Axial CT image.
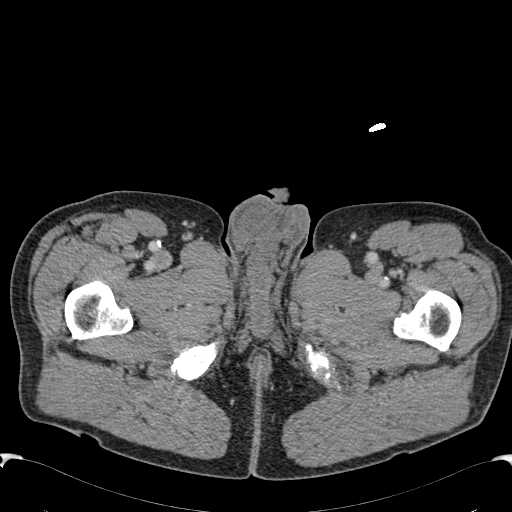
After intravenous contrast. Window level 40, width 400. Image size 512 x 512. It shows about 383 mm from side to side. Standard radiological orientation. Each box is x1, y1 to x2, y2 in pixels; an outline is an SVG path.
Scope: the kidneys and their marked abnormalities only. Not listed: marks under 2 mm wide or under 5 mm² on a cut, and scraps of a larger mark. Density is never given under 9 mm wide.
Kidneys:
The slice lies below the level of the kidneys, by about 24 cm; no kidney tissue is cut.